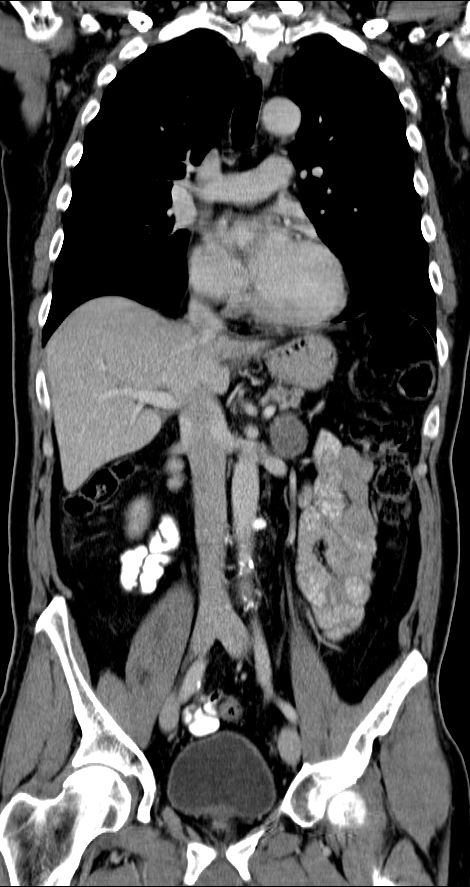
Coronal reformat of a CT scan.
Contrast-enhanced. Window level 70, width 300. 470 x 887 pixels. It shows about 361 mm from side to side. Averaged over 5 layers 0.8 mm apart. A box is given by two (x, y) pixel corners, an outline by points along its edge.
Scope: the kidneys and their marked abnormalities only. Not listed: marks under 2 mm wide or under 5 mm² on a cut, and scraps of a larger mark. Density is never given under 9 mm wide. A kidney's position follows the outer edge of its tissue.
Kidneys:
The right renal parenchyma is at (127, 496)-(149, 536). The left kidney is not seen on this cut.
The right kidney shows no marked focal lesion here.